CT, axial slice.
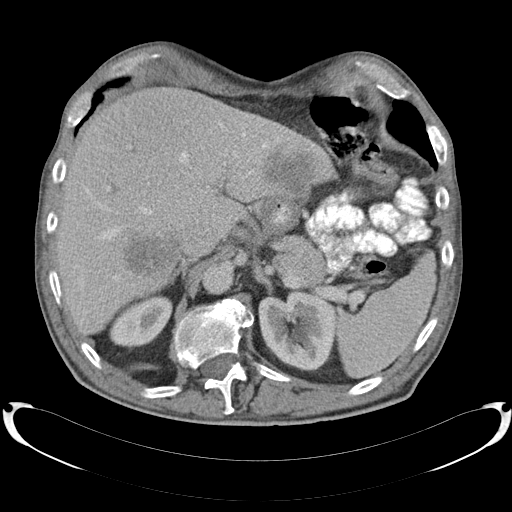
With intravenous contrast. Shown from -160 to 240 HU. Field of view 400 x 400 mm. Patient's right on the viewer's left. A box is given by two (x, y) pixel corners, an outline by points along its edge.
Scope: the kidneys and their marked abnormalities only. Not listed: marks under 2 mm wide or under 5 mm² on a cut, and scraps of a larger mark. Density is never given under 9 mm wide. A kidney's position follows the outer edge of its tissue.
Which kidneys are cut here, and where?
Right kidney (109, 296)-(174, 348), at the level of its upper third. Left kidney tissue: (257, 289)-(337, 372).
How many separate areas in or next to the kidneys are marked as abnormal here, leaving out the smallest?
None.
No focal abnormality is marked in either kidney on this image.